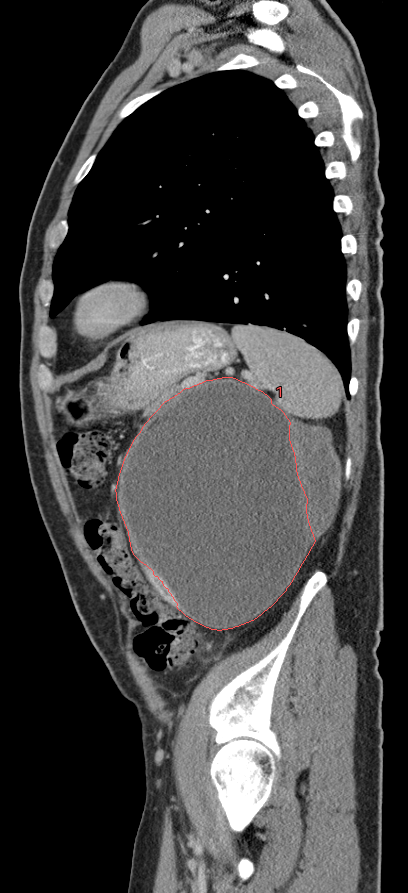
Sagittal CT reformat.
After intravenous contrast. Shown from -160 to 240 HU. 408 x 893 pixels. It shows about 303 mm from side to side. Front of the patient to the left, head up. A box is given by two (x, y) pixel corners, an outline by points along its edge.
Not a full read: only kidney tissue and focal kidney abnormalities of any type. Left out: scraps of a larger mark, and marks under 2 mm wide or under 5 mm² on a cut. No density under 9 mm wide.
Left kidney tissue: in two parts, outline (136, 557) (149, 565) (155, 571) (155, 573) (157, 575) (159, 575) (160, 578) (164, 581) (165, 585) (170, 588) (170, 591) (174, 594) (175, 598) (179, 603) (178, 608) (158, 590) (143, 572) (140, 568) and outline (284, 414) (313, 425) (319, 431) (321, 429) (329, 431) (331, 433) (331, 444) (334, 448) (337, 457) (340, 460) (341, 496) (335, 511) (334, 519) (316, 542) (313, 540) (307, 524) (305, 515) (306, 500) (296, 476) (294, 457) (288, 442) (288, 422).
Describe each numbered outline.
1. The left kidney has an abnormality of 18.6 x 14.8 cm, about 15 HU inside, close to water in density, darker than the nearby kidney tissue (about 40 HU).